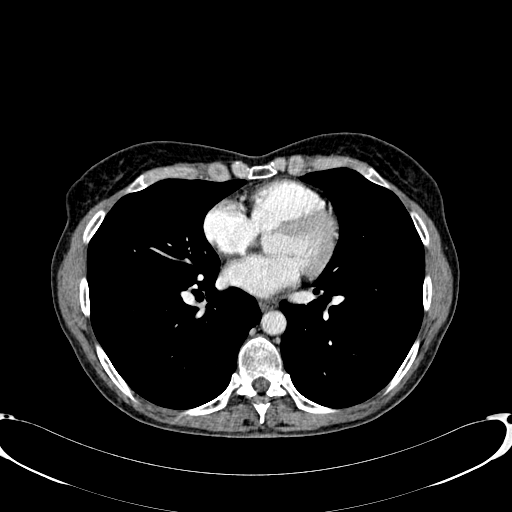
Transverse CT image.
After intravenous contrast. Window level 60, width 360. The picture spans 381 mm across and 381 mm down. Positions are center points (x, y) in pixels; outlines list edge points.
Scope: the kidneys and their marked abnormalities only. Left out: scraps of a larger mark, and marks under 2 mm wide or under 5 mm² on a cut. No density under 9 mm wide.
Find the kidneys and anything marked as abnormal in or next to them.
This slice is about 10 cm above the level of the kidneys and shows no kidney.